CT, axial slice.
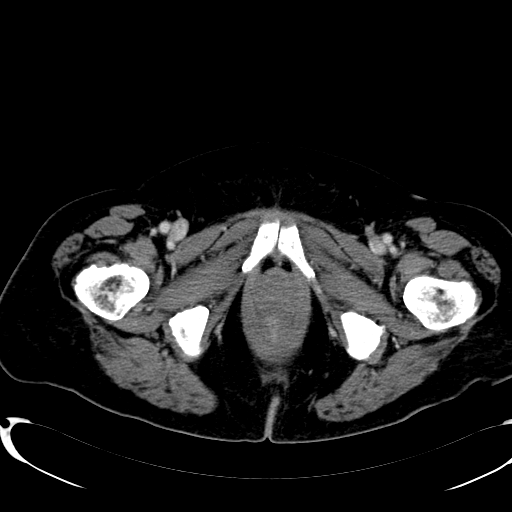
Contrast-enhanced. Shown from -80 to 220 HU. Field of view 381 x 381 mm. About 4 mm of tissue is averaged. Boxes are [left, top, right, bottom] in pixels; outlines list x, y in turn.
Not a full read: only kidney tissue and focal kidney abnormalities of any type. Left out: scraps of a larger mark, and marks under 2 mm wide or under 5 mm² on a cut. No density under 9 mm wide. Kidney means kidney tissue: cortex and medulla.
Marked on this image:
No kidney is on this slice, which lies about 19 cm below the level of the kidneys.